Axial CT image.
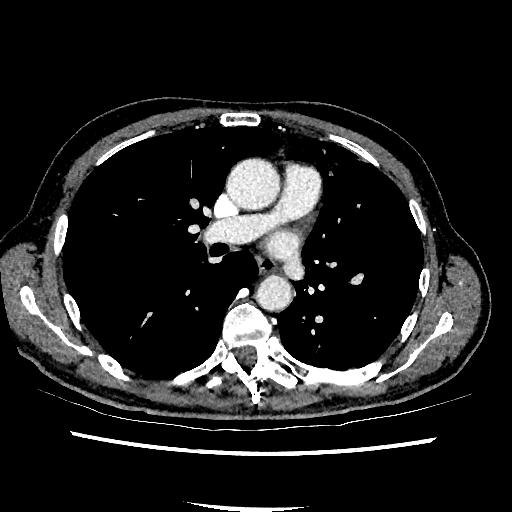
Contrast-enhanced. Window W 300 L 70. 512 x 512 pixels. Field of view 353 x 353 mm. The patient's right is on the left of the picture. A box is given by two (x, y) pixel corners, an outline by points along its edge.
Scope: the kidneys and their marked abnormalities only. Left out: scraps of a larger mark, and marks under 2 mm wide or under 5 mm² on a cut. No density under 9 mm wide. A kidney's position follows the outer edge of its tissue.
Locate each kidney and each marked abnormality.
The slice lies above the level of the kidneys, by roughly 13 cm; no kidney tissue is cut.